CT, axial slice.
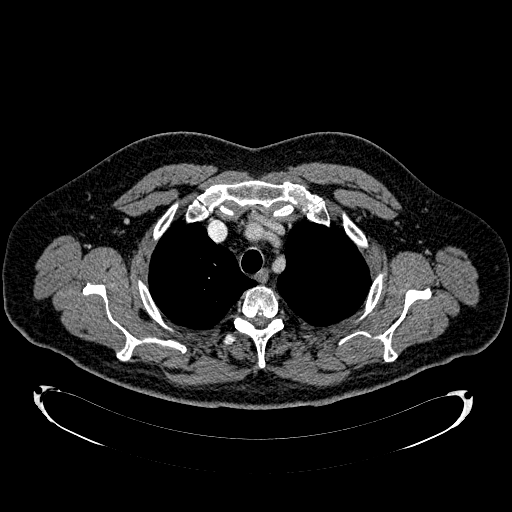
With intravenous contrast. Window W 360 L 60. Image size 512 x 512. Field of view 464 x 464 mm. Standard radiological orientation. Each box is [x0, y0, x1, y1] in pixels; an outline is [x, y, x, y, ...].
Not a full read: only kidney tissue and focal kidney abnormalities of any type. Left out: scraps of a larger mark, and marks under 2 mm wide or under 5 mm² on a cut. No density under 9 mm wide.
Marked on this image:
No kidney is on this slice, which lies about 24 cm above the level of the kidneys.